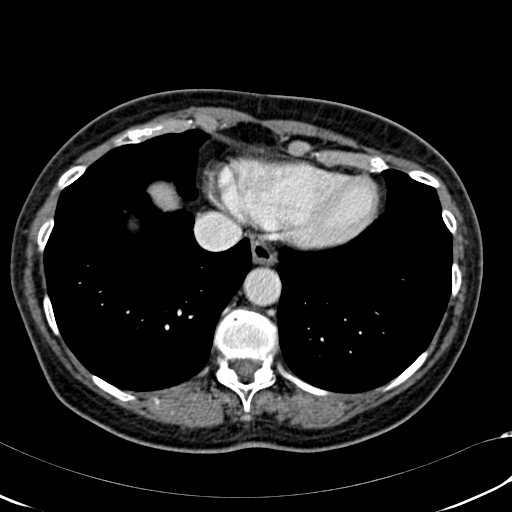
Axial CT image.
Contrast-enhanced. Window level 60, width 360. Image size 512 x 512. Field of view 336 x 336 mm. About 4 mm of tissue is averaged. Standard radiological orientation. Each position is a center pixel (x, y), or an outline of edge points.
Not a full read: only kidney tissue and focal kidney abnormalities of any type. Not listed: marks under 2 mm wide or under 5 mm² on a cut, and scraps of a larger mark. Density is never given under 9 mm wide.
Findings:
This slice is about 5 cm above the level of the kidneys and shows no kidney.